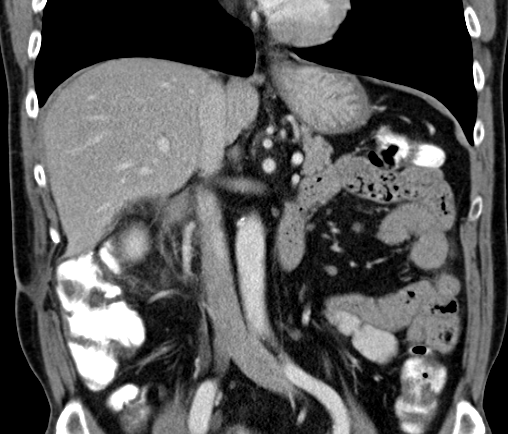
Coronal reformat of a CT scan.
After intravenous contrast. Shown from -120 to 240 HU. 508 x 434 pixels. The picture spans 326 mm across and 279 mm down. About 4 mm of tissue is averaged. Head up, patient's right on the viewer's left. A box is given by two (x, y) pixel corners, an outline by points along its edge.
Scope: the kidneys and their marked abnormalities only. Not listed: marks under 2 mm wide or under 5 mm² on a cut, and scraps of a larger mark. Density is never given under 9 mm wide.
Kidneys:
The right renal parenchyma is at (118, 224)-(149, 262). The left kidney is not seen on this cut.
The right kidney shows no marked focal lesion here.